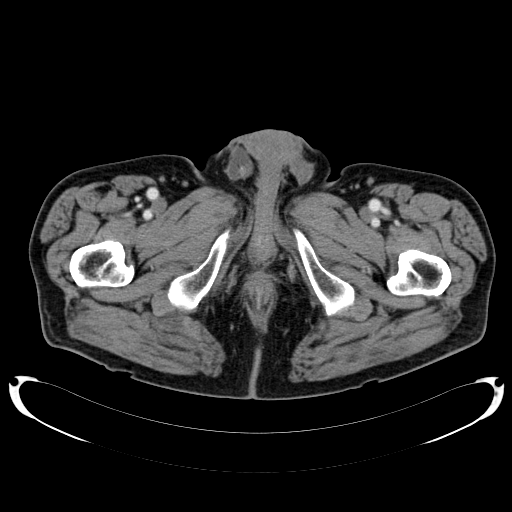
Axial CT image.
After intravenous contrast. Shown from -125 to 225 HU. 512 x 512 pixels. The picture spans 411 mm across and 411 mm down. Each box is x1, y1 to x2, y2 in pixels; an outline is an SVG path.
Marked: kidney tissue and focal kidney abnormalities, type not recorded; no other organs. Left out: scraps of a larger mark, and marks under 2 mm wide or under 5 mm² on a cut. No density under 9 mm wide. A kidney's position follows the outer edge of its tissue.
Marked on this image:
The slice lies below the level of the kidneys, by roughly 21 cm; no kidney tissue is cut.